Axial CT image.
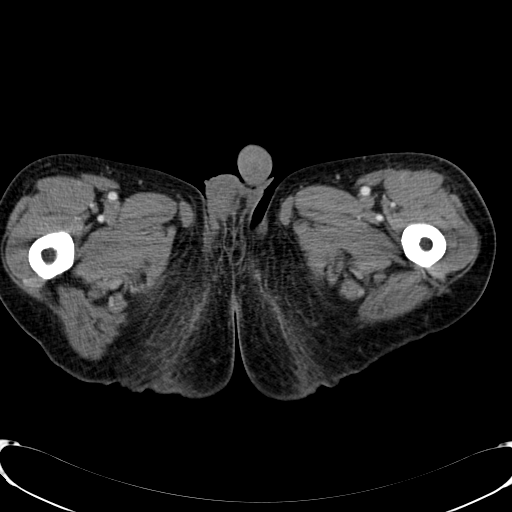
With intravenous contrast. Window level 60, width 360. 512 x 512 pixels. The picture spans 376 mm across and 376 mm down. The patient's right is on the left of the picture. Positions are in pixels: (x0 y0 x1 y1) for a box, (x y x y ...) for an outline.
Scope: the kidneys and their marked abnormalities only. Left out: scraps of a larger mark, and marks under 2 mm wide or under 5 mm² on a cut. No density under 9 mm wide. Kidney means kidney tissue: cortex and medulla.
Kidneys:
No kidney is on this slice, which lies about 24 cm below the level of the kidneys.